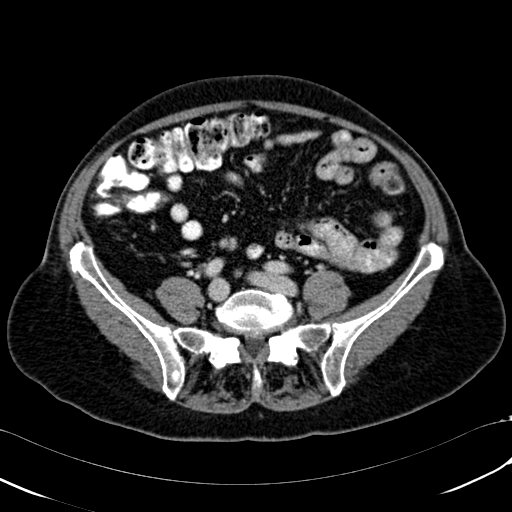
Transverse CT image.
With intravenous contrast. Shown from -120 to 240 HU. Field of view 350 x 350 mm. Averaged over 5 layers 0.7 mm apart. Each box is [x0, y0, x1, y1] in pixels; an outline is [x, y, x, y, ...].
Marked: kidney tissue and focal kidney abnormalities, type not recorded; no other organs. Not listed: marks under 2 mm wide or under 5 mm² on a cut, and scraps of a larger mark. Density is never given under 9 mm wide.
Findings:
The slice lies below the level of the kidneys, by roughly 4 cm; no kidney tissue is cut.